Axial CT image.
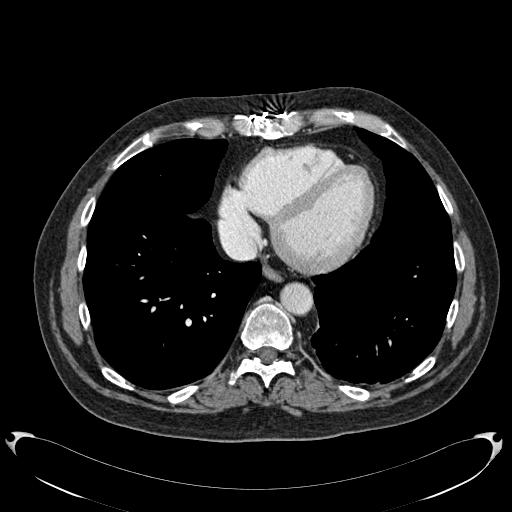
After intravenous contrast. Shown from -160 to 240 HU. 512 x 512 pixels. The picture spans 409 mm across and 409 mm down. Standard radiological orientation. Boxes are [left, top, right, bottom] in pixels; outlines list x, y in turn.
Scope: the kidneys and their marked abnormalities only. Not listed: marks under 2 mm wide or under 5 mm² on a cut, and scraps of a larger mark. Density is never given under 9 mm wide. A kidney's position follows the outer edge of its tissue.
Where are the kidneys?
This slice is about 5 cm above the level of the kidneys and shows no kidney.
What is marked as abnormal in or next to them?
None.